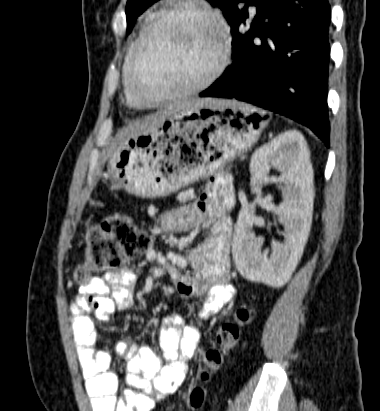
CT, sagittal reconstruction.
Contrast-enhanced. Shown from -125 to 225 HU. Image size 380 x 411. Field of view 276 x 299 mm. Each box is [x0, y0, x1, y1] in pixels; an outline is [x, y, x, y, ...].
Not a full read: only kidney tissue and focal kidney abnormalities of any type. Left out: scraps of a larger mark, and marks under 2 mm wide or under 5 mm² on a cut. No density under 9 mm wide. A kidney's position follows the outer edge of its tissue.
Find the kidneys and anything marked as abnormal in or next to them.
Left kidney tissue: [230, 128, 316, 291].
No abnormality is recorded in the left kidney on this cut.